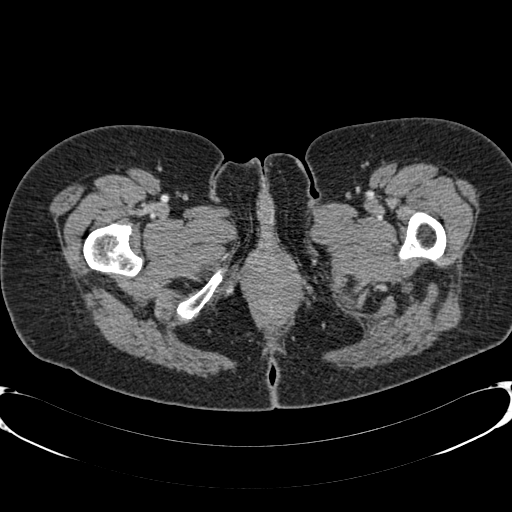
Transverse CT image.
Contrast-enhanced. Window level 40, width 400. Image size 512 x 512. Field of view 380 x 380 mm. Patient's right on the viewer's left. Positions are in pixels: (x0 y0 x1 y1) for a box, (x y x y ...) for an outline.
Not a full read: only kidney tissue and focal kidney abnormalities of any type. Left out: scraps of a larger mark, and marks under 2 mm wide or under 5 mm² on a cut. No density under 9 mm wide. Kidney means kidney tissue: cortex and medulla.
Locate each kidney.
The slice lies below the level of the kidney, by roughly 21 cm; no kidney tissue is cut.
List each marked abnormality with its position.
None.